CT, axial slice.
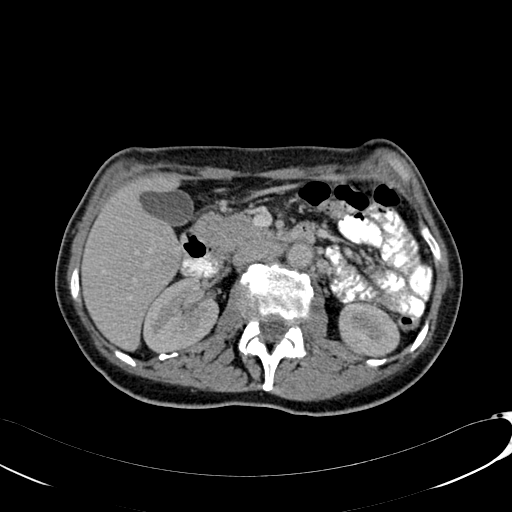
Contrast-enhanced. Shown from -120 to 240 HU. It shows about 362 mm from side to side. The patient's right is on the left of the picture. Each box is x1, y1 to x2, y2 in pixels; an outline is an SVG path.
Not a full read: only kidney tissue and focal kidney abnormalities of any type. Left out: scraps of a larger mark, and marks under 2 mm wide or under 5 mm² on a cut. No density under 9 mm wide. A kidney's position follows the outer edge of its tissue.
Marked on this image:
Right kidney tissue: outline M186 278H198L196 280L199 281L202 290L206 294L214 298L215 303L218 306V316L214 326L200 341L189 348L181 349L174 352L154 351L147 345L143 337L144 323L151 305L153 301L157 297H159L168 287Z, at the level of its interpolar region. Left kidney tissue: outline M351 303H366L373 307H378L392 317V319L395 321L397 329L399 330L400 334L399 341L397 342L396 347L392 351H390L388 354L366 356L354 350L341 338V333L339 332V315L341 314V311L344 309V307H347Z; the slice crosses its lower pole.
No focal lesion is recorded in either kidney on this cut.